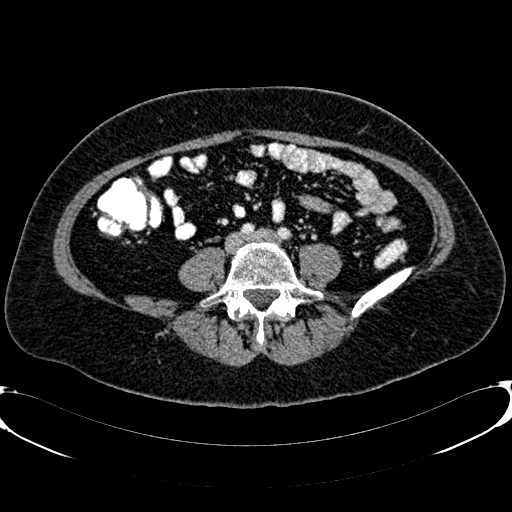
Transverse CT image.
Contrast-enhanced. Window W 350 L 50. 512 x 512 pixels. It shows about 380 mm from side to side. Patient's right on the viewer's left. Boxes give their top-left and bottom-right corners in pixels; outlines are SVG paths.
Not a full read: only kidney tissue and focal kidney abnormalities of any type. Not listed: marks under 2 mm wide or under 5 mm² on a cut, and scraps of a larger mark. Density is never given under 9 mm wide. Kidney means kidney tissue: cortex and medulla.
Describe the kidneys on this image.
This slice is less than 3 cm below the level of the kidney and shows no kidney.